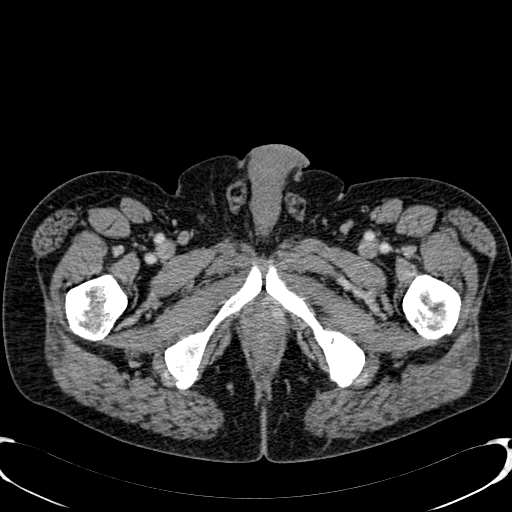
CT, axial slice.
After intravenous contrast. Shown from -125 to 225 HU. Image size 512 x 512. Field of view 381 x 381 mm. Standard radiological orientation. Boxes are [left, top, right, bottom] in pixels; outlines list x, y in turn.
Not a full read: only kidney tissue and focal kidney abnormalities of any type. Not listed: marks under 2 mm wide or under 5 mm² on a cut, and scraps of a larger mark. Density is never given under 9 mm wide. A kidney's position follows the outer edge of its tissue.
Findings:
No kidney is on this slice, which lies roughly 22 cm below the level of the kidneys.